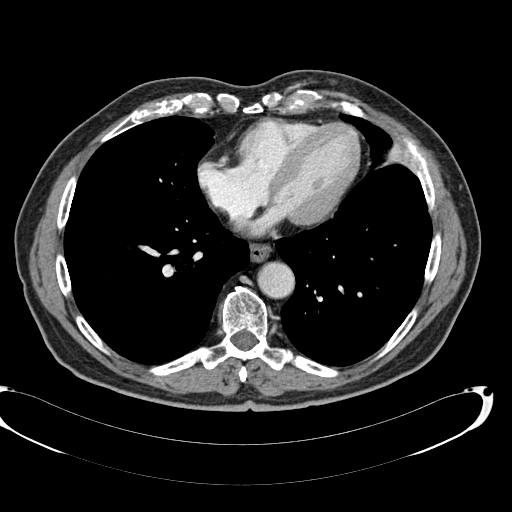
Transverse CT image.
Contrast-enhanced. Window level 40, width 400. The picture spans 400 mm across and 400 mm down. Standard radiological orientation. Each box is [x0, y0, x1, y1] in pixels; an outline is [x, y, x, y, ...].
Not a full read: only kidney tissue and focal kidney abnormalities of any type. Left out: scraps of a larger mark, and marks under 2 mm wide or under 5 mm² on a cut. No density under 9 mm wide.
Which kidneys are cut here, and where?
This slice is about 11 cm above the level of the kidney and shows no kidney.
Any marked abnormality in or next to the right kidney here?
No.
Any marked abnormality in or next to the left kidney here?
No.